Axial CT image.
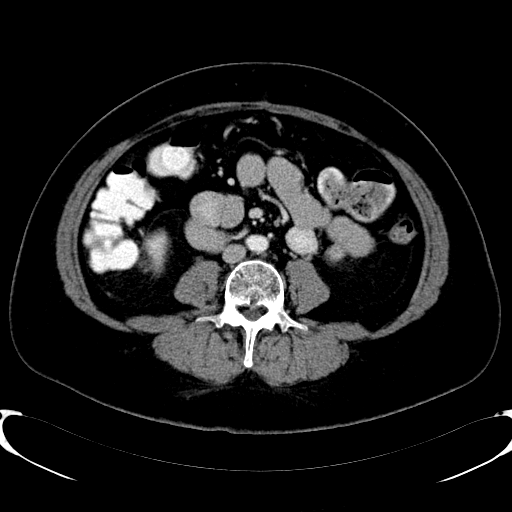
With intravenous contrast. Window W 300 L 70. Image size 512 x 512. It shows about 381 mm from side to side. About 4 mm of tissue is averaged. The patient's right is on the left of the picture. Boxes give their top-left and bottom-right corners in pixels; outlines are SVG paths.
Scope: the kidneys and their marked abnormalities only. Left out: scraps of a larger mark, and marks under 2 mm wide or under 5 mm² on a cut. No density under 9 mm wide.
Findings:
Right kidney tissue: outline M159 230L165 231V233L167 234L168 246L167 250L165 251L164 255L165 260L163 268L160 271H153L148 264V257L150 253L148 248L145 245V241L146 238L148 237V235H150L153 232Z. The left kidney is not seen on this cut.
No focal abnormality is recorded in the right kidney on this cut.